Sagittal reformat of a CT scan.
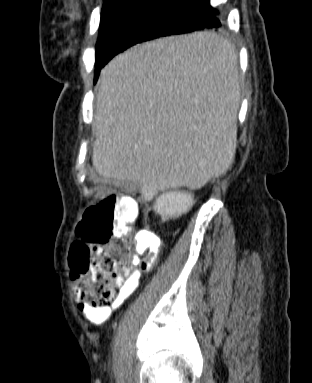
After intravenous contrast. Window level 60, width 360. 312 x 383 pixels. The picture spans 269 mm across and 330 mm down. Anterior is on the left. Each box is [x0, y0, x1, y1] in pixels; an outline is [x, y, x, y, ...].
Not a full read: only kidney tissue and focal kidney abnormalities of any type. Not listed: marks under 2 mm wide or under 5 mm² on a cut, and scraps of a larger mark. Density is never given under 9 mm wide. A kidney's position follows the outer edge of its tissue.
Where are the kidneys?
Right kidney [151, 190, 197, 221].
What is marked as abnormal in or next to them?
No lesion is recorded in the right kidney on this cut.